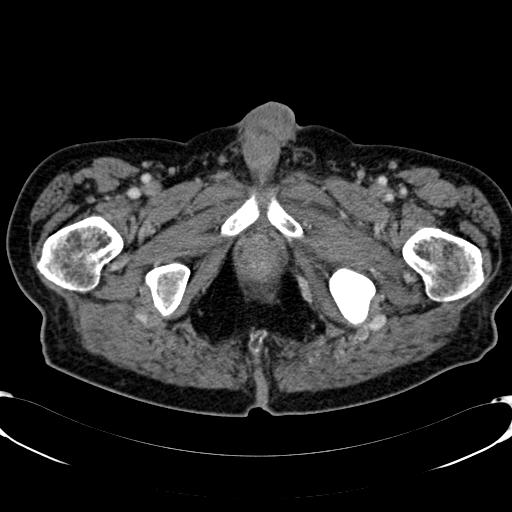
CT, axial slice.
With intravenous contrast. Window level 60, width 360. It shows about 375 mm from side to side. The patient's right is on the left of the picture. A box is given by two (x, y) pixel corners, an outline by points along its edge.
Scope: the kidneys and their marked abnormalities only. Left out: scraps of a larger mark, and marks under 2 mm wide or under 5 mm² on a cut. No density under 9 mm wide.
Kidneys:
The slice lies below the level of the kidneys, by about 21 cm; no kidney tissue is cut.